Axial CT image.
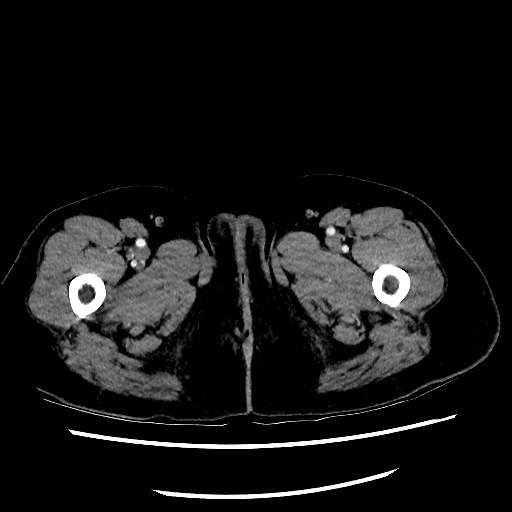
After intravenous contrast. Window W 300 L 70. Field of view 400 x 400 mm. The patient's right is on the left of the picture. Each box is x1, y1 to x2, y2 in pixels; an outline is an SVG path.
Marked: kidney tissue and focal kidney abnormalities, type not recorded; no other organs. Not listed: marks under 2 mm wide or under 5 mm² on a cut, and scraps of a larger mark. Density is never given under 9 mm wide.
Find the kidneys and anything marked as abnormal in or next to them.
No kidney is on this slice, which lies about 22 cm below the level of the kidneys.